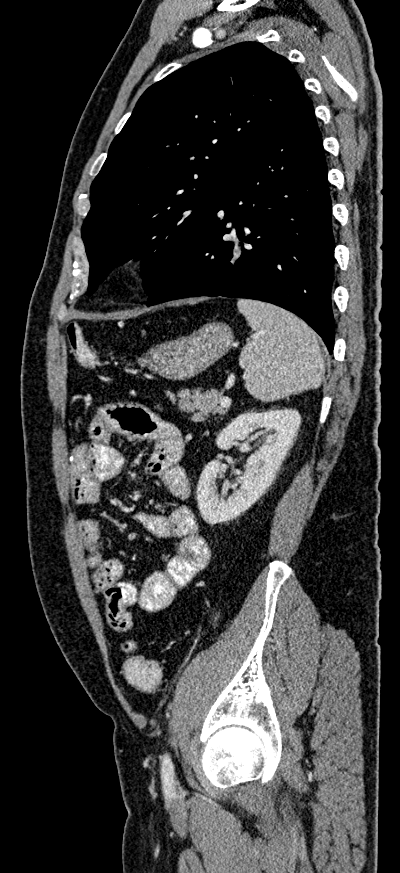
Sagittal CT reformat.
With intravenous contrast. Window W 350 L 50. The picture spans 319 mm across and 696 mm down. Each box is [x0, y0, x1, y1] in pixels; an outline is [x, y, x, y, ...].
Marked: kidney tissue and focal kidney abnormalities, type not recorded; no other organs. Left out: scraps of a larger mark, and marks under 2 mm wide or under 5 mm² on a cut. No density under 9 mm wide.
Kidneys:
Left kidney [196, 406, 303, 526].
No lesion is recorded in the left kidney on this cut.